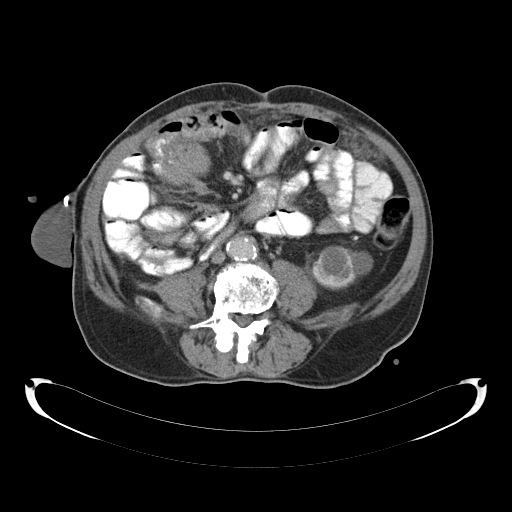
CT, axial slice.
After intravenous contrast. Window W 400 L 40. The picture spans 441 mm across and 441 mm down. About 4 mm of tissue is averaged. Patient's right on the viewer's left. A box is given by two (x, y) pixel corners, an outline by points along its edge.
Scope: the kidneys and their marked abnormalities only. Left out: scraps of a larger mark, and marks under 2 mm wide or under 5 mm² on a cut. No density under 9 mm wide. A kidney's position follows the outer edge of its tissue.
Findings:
The right kidney is not seen on this cut. Left kidney tissue: outline (342, 247) (348, 249) (347, 252) (351, 258) (353, 265) (353, 270) (357, 279) (354, 282) (347, 285) (346, 287) (342, 289) (331, 289) (319, 285) (315, 280) (313, 272) (313, 264) (319, 253) (321, 253) (322, 257) (321, 259) (322, 266) (326, 272) (339, 278) (346, 278) (349, 275) (350, 269) (348, 266) (346, 255), cut through its lower third.
The left kidney has a focal lesion of 32 x 24 mm, anterior part, at (320, 245)-(351, 279); average density 20 HU, lower than the kidney tissue beside it (about 90 HU). 27 x 22 mm focal lesion of the left kidney, at (346, 249)-(375, 279); about 15 HU inside, close to water in density, lower than the kidney tissue beside it (about 80 HU).